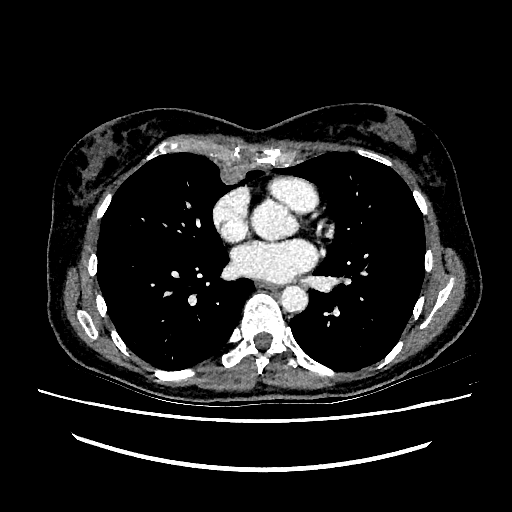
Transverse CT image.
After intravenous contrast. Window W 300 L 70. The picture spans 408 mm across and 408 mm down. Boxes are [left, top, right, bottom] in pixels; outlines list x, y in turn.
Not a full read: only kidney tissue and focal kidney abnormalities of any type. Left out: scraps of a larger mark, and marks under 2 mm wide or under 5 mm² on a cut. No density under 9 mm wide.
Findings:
The slice lies above the level of the kidneys, by about 11 cm; no kidney tissue is cut.